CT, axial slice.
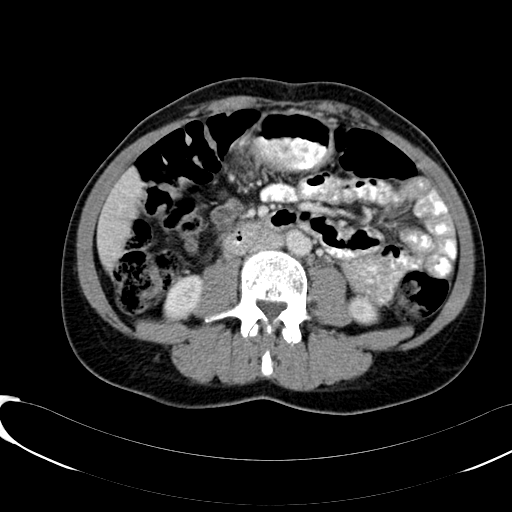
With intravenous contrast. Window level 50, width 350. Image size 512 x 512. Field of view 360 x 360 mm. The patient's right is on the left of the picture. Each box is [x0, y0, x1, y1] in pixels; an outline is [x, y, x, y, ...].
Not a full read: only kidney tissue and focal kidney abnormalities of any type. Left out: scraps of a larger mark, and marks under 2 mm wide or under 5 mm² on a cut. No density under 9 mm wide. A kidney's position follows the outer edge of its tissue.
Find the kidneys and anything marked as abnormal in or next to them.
Right kidney tissue: outline [188, 276, 199, 276, 202, 279, 202, 297, 200, 300, 200, 305, 186, 319, 166, 318, 164, 315, 164, 304, 166, 301, 166, 297, 168, 296, 169, 290, 179, 279]; the slice crosses its lower pole. Left kidney tissue: outline [357, 296, 363, 297, 364, 299, 367, 299, 369, 302, 373, 303, 375, 306, 378, 307, 378, 320, 375, 323, 373, 324, 361, 324, 358, 323, 357, 321, 354, 321, 350, 319, 350, 314, 348, 313, 348, 303, 350, 302, 351, 299, 353, 299, 354, 297]; the slice crosses its lower pole.
No focal abnormality is recorded in either kidney on this cut.